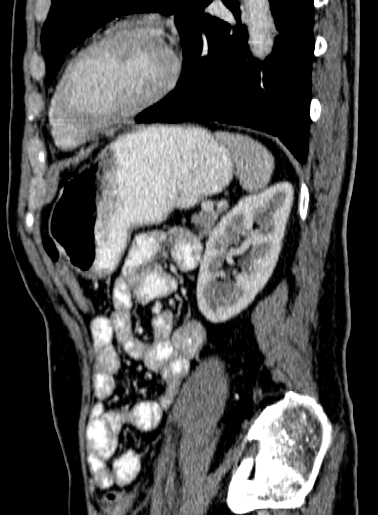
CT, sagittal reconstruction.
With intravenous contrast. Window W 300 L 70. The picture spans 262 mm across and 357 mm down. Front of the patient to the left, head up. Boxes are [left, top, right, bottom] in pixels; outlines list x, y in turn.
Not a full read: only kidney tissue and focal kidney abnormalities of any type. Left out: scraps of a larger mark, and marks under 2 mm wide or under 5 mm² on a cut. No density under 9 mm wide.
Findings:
Left kidney [195, 180, 296, 326].
The left kidney shows no marked abnormality here.